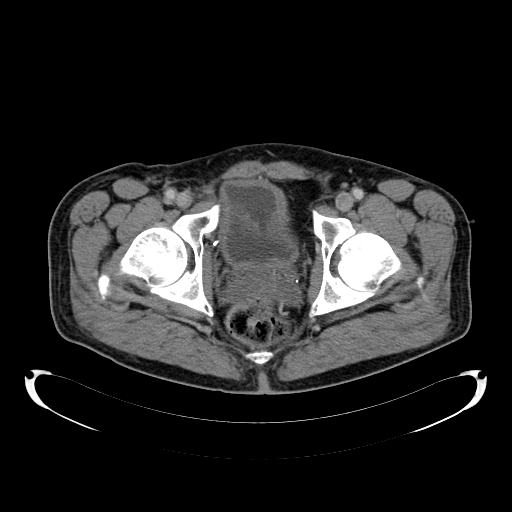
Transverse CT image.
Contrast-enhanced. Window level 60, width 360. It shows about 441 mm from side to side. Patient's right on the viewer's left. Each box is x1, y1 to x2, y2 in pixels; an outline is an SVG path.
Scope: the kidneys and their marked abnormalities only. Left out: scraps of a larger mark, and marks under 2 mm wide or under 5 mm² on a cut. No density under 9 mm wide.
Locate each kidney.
No kidney is on this slice, which lies roughly 15 cm below the level of the kidneys.
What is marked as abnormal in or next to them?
None.